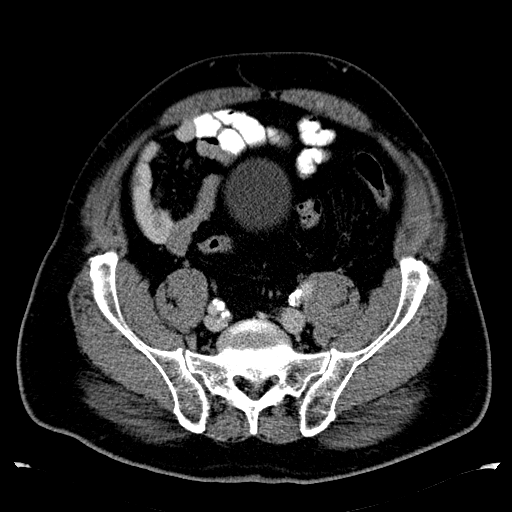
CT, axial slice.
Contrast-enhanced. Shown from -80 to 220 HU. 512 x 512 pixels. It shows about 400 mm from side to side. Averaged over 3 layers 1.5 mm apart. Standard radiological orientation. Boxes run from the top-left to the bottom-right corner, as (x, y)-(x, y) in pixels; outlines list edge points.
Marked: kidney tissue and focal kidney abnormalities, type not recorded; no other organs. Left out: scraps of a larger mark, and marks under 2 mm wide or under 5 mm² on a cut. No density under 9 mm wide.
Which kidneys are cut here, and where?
The slice lies below the level of the kidneys, by about 8 cm; no kidney tissue is cut.
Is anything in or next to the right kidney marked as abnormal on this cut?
No.
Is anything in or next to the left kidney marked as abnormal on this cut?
No.